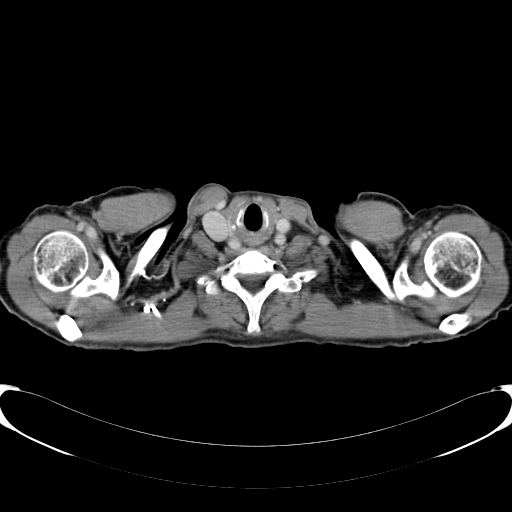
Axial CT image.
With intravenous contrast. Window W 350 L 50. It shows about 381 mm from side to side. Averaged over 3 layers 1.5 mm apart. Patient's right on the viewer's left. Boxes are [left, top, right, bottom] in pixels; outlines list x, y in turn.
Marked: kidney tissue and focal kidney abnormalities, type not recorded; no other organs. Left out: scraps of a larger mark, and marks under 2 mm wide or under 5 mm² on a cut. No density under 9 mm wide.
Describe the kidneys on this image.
This slice is roughly 25 cm above the level of the kidneys and shows no kidney.